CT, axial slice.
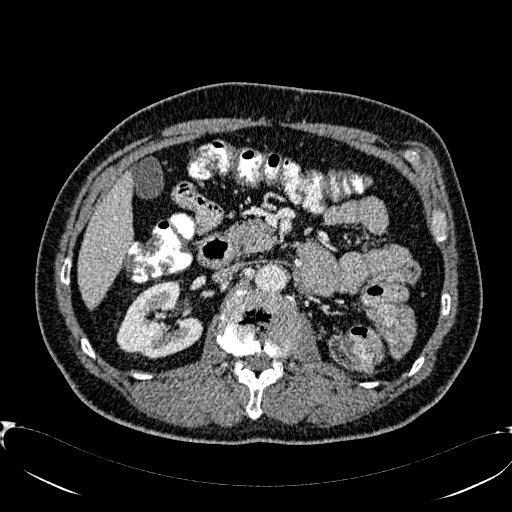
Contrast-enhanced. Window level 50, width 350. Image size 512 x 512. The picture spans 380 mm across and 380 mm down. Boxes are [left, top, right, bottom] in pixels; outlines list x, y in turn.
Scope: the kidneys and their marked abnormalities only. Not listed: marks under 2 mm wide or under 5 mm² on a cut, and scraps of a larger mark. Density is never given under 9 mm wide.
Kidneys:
Right kidney tissue: outline [164, 283, 177, 284, 179, 286, 179, 296, 172, 307, 167, 309, 160, 308, 155, 310, 149, 317, 148, 320, 152, 323, 155, 322, 163, 328, 166, 328, 166, 330, 169, 333, 176, 331, 180, 327, 181, 322, 183, 320, 198, 320, 201, 324, 202, 330, 197, 340, 190, 346, 178, 352, 162, 356, 159, 358, 146, 356, 140, 352, 128, 351, 121, 347, 117, 341, 120, 326, 123, 323, 123, 319, 125, 321, 125, 320, 129, 310, 136, 301, 136, 299, 150, 288], at the level of its middle third. The left renal fossa holds no kidney.
No focal abnormality is recorded in the right kidney on this cut.